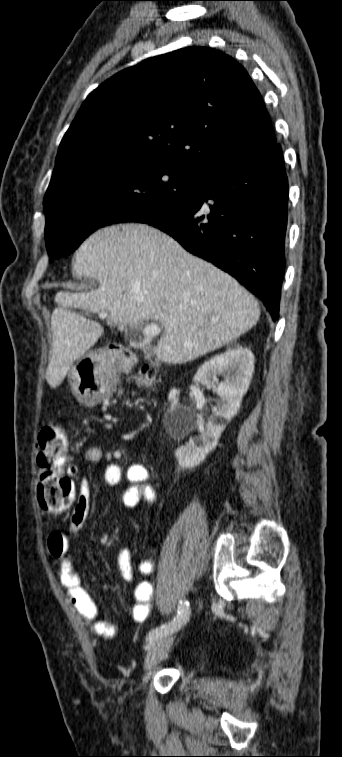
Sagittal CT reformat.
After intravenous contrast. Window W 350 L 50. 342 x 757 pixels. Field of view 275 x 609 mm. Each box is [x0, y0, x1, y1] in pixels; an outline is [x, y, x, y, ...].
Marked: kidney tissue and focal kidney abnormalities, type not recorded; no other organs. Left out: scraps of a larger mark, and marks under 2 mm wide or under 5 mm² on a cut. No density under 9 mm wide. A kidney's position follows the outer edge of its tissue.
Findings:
Right kidney tissue: outline [239, 347, 250, 349, 254, 355, 254, 371, 252, 374, 250, 384, 242, 398, 241, 404, 235, 416, 229, 420, 224, 416, 212, 417, 215, 425, 226, 425, 226, 429, 221, 434, 222, 436, 219, 440, 218, 445, 198, 466, 194, 468, 180, 468, 175, 452, 179, 446, 183, 445, 189, 440, 191, 436, 201, 430, 202, 424, 208, 417, 218, 398, 212, 384, 199, 384, 195, 380, 194, 375, 206, 360, 213, 356, 217, 356, 222, 352, 225, 352, 227, 349, 237, 349].
The right kidney has a focal abnormality of 8 mm, at [195, 437, 204, 448]. Focal abnormality of the right kidney, at [210, 436, 215, 442]; smaller than 5 mm in this plane. 14 mm focal abnormality of the right kidney, middle third, at [211, 415, 229, 427]; average density -5 HU, close to water in density. The right kidney has a focal abnormality of 11 mm, upper third, at [226, 340, 242, 350].